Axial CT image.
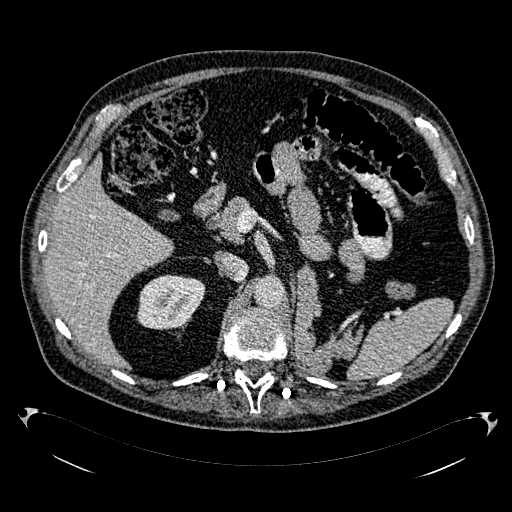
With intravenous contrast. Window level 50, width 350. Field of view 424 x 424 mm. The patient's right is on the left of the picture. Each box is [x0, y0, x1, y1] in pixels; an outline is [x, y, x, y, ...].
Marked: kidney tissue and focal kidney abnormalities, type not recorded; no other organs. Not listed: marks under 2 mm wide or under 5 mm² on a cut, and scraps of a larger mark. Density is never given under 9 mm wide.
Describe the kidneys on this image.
Right kidney tissue: [136, 274, 206, 331], cut through its upper pole. No left kidney on this image.
The right kidney shows no marked abnormality here.